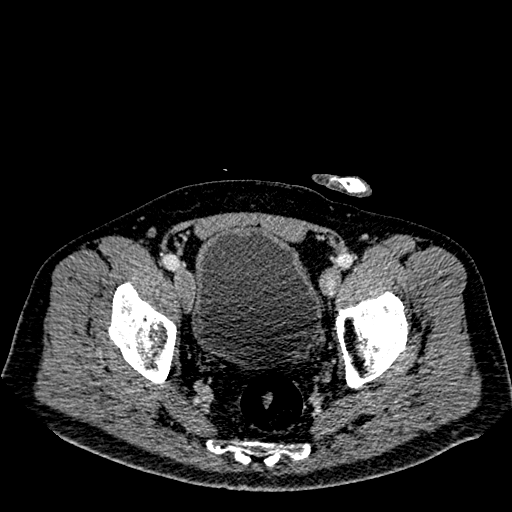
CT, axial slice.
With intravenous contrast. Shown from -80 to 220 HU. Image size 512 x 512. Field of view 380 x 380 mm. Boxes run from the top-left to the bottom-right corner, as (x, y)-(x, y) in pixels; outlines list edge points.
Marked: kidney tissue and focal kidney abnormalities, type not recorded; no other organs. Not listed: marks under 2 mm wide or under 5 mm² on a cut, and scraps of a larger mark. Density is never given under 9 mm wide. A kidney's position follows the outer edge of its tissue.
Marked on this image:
No kidney is on this slice, which lies about 13 cm below the level of the kidney.